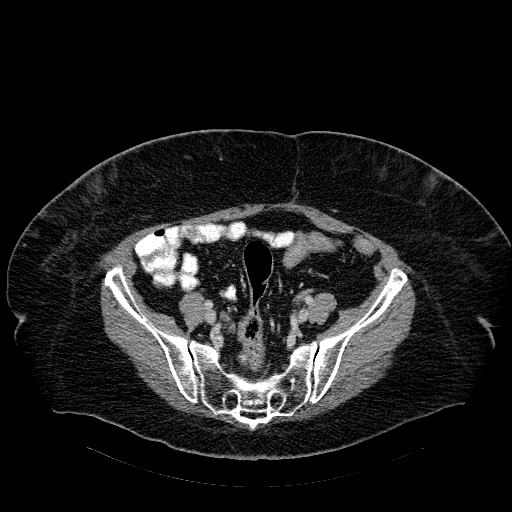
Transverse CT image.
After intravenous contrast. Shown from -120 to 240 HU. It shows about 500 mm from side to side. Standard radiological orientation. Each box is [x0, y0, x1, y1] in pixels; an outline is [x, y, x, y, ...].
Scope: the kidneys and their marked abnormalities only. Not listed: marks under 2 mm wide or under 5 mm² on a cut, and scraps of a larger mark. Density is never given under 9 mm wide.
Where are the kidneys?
The slice lies below the level of the kidneys, by roughly 11 cm; no kidney tissue is cut.
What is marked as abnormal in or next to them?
None.